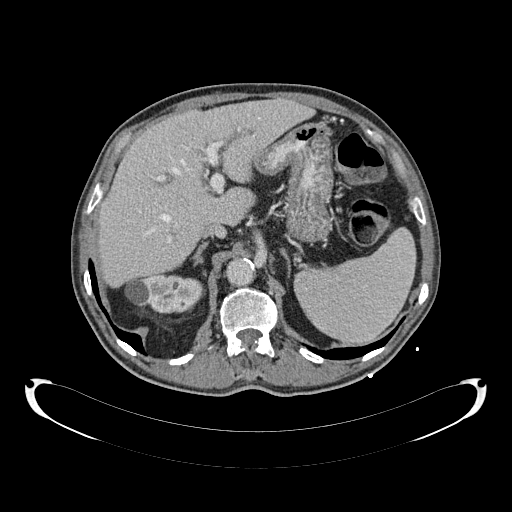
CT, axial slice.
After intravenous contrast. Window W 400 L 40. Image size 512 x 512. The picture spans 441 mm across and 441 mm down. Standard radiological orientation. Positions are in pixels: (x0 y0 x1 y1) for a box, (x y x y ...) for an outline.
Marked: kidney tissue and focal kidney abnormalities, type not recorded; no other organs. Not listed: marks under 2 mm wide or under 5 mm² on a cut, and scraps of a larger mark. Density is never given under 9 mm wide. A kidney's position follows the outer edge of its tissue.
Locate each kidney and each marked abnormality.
Right kidney tissue: outline (153 276 165 276 167 278 169 276 177 276 193 279 197 281 202 288 201 299 197 305 192 309 185 310 180 313 154 313 147 307 141 306 149 297 148 289 142 280 149 279). No left kidney on this image.
[{"finding": "lesion", "kidney": "right", "site": "lateral part", "size": "2.3 x 2.0 cm", "density": "mean about 5 HU, close to water in density", "location": "(123 278 150 306)"},
{"finding": "lesion", "kidney": "right", "notes": "under 5 mm on this cut", "location": "(164 272 170 279)"},
{"finding": "lesion", "kidney": "right", "size": "0.7 x 0.5 cm", "location": "(172 281 180 291)"},
{"finding": "lesion", "kidney": "right", "site": "posteromedial part", "size": "0.5 x 0.3 cm", "location": "(180 299 186 307)"}]